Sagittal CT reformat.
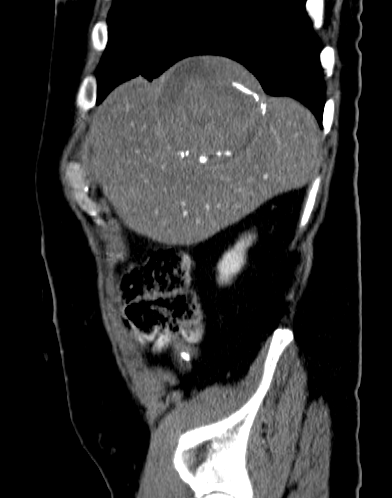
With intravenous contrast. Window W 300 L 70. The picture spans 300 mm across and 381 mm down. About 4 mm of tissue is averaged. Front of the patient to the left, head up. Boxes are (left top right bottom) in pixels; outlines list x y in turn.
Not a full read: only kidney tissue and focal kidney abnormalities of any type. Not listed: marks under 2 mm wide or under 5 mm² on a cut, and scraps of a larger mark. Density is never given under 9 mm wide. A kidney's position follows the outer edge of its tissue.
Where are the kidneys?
Right kidney tissue: outline (249 239 250 242 245 249 245 259 239 271 229 281 220 281 219 278 219 264 220 261 223 258 223 256 229 250 232 249 240 240 247 240).
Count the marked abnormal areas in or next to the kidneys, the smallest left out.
None.
The right kidney shows no marked abnormality here.